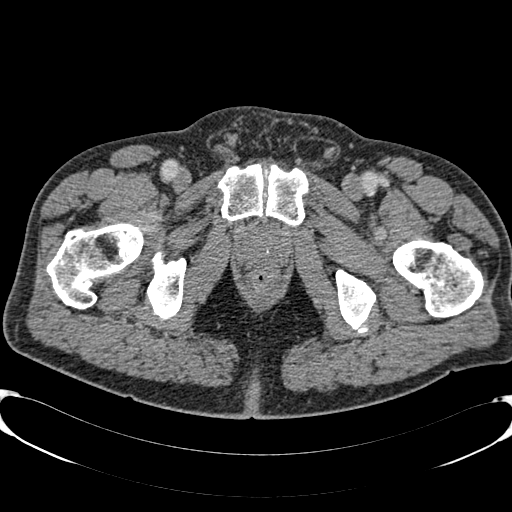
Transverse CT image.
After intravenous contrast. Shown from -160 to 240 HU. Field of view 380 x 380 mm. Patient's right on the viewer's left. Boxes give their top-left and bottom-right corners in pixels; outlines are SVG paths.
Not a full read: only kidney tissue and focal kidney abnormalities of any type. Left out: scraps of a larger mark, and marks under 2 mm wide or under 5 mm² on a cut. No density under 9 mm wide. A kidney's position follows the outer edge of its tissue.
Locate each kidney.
This slice is about 19 cm below the level of the kidneys and shows no kidney.
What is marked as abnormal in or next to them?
None.